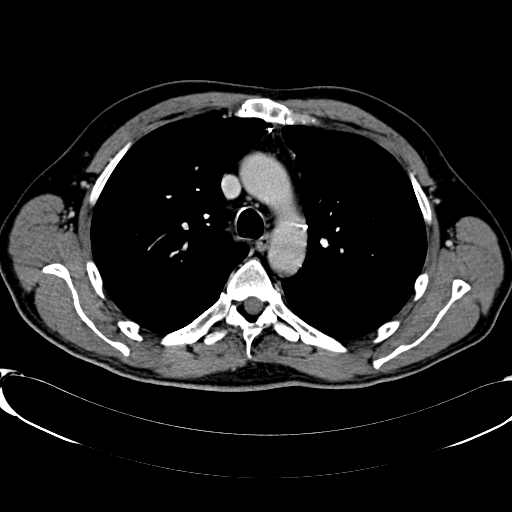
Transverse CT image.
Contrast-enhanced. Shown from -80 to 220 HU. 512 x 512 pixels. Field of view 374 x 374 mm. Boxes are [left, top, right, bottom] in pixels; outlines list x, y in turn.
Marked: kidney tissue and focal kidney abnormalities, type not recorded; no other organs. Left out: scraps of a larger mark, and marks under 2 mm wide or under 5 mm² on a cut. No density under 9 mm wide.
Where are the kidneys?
The slice lies above the level of the kidneys, by roughly 17 cm; no kidney tissue is cut.
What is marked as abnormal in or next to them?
None.